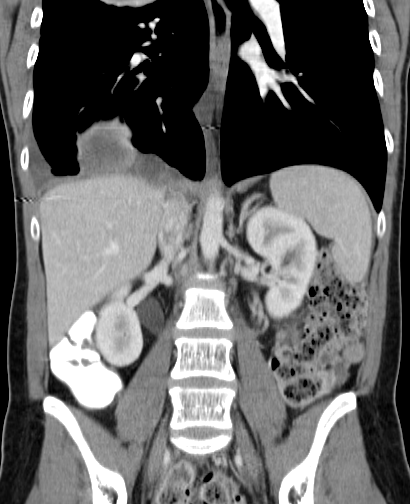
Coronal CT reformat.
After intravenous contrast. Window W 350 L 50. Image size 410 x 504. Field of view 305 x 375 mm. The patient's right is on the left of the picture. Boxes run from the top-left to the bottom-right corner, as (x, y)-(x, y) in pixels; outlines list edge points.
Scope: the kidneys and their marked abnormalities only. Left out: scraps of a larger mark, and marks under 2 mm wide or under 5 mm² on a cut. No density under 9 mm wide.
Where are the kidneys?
Right kidney tissue: (93, 284)-(145, 369). Left kidney (245, 205)-(318, 323).
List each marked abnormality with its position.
- Left renal lesion, at (284, 327)-(301, 334); seen only at its margin on this cut.
The right kidney shows no marked lesion here.